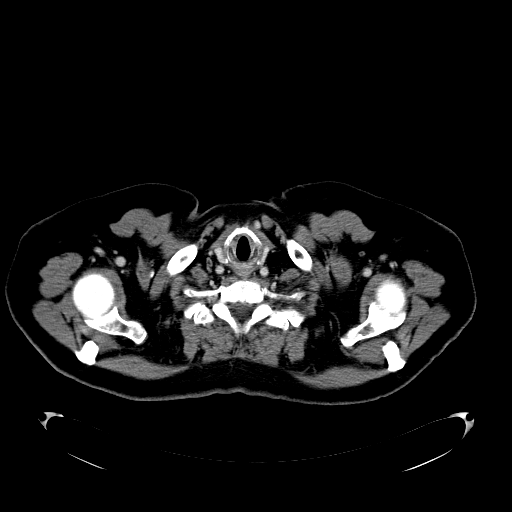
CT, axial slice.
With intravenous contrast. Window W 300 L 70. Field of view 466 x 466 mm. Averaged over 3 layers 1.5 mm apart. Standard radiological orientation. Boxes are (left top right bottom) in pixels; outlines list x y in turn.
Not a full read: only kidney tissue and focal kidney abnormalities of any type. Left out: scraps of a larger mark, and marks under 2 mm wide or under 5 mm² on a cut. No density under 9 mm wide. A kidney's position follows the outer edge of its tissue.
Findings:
No kidney is on this slice, which lies about 31 cm above the level of the kidneys.